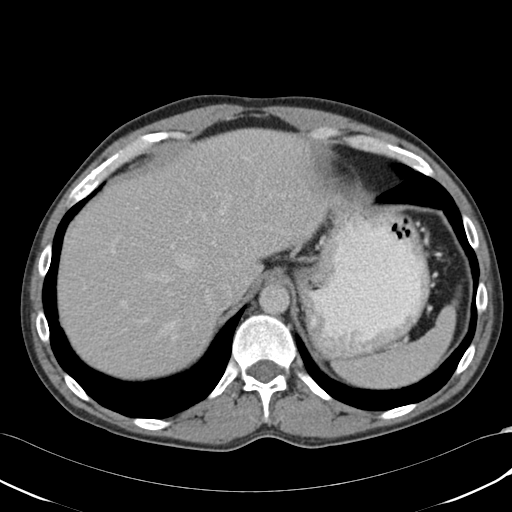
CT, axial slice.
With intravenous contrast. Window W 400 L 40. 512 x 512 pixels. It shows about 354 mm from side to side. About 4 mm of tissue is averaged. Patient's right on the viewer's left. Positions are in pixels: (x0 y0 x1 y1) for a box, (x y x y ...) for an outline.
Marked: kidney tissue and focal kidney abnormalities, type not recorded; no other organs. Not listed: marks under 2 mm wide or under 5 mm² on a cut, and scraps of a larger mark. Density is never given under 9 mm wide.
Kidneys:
This slice is about 3 cm above the level of the kidneys and shows no kidney.